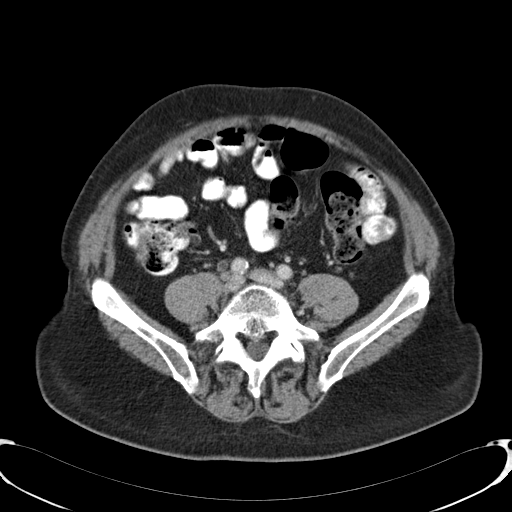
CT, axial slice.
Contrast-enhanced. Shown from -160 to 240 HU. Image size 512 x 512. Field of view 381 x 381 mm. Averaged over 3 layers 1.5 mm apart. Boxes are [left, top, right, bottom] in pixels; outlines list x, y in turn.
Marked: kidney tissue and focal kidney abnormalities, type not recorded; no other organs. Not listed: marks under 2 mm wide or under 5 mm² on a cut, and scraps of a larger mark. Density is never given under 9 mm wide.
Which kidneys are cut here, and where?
The slice lies below the level of the kidneys, by roughly 5 cm; no kidney tissue is cut.
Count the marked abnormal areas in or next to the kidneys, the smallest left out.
None.